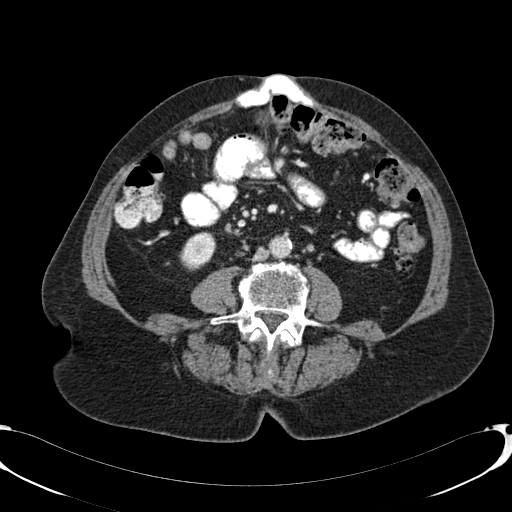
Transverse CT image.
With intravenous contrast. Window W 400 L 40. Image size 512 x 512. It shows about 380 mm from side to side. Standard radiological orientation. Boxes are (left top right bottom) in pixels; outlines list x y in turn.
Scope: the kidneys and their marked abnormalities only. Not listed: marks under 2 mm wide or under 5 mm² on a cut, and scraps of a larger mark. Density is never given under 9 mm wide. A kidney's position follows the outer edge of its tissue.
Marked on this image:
Right kidney tissue: outline (202 234 208 234 212 236 214 240 214 250 211 256 205 262 194 269 188 267 184 261 183 257 184 247 186 243 193 237); the slice crosses its lower pole. No left kidney on this image.
No focal lesion is recorded in the right kidney on this cut.